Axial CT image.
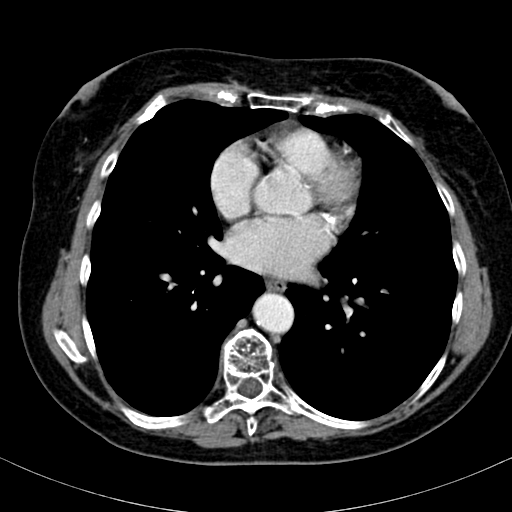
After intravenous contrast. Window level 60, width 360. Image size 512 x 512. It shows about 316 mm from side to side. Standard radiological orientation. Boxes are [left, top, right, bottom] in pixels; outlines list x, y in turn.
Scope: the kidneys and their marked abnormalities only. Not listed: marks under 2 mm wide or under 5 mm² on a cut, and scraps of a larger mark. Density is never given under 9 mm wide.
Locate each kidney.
The slice lies above the level of the kidneys, by about 5 cm; no kidney tissue is cut.
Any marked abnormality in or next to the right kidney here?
No.
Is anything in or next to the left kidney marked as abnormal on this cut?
No.